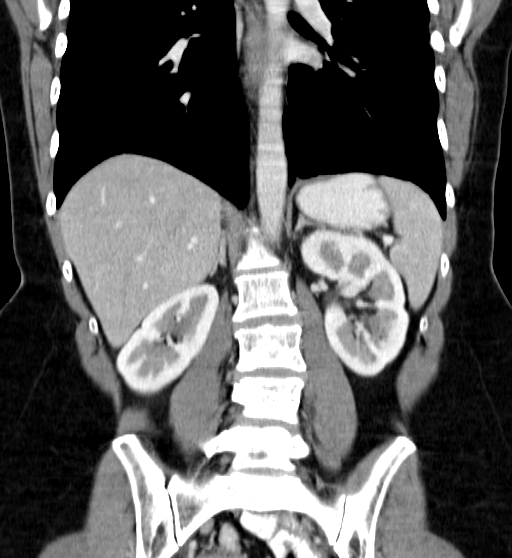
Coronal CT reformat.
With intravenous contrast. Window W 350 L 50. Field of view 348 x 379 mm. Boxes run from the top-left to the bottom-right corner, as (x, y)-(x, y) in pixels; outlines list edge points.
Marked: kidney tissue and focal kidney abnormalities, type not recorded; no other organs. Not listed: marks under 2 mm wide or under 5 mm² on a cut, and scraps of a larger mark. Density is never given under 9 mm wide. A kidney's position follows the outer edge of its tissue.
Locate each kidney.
Right kidney tissue: (115, 283)-(221, 395). The left renal parenchyma is at (300, 230)-(411, 378).
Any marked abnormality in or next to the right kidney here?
No. No focal abnormality is marked in the right kidney on this image.
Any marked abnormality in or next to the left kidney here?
No. No lesion is recorded in the left kidney on this cut.